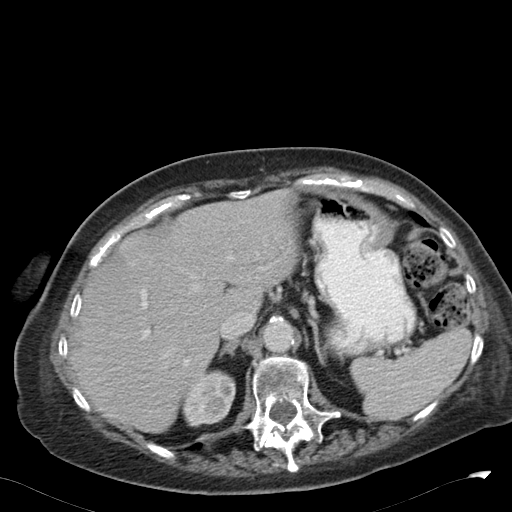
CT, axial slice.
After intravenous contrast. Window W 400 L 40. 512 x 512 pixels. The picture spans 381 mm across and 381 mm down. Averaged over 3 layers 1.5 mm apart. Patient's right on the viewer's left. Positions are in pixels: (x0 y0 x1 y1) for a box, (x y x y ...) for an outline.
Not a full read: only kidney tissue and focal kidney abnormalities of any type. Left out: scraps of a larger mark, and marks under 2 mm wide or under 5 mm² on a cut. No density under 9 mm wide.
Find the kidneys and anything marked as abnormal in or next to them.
Right kidney (180 370 238 429), at the level of its upper third. This cut lies at the very end of the left kidney.
No focal abnormality is marked in the right kidney on this image.